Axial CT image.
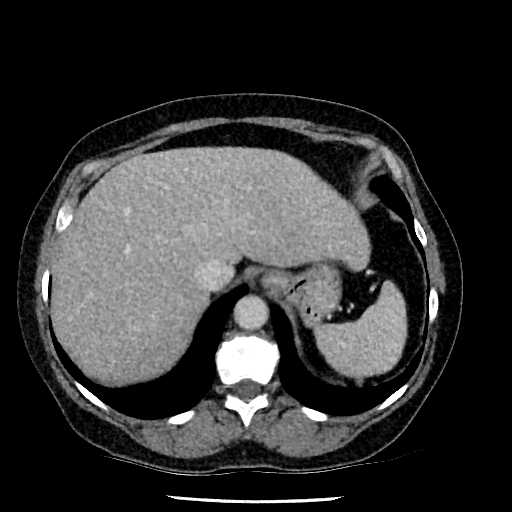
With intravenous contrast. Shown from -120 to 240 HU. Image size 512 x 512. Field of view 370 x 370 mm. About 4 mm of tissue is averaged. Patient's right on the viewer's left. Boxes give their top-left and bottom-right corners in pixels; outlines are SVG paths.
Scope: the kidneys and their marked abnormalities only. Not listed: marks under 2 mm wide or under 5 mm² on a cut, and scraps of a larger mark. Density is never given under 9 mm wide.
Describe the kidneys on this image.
No kidney is on this slice, which lies roughly 3 cm above the level of the kidneys.